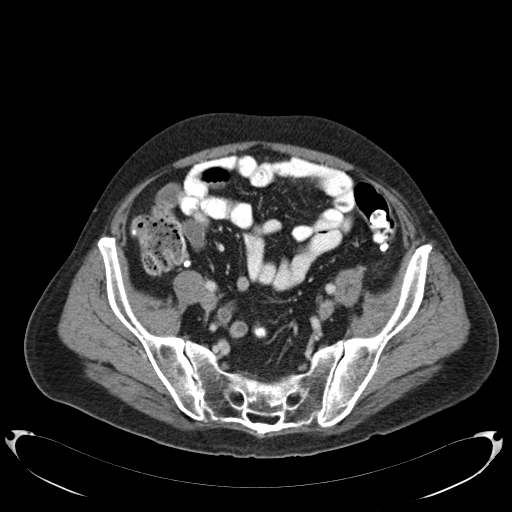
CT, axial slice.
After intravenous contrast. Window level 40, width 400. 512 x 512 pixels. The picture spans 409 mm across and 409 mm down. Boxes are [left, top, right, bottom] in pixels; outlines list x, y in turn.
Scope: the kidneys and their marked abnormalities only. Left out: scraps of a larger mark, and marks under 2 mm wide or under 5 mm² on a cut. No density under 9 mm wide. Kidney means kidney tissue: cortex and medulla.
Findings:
This slice is roughly 10 cm below the level of the kidneys and shows no kidney.